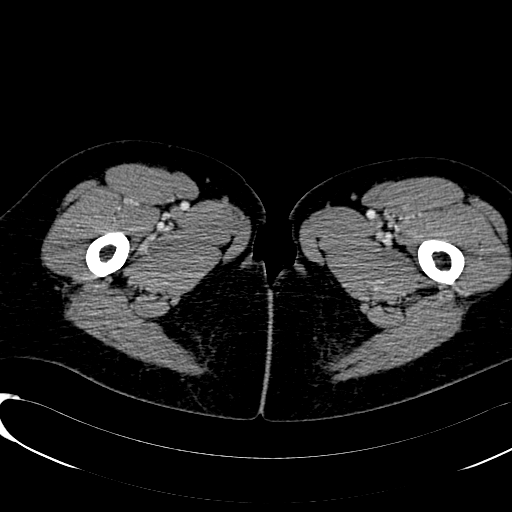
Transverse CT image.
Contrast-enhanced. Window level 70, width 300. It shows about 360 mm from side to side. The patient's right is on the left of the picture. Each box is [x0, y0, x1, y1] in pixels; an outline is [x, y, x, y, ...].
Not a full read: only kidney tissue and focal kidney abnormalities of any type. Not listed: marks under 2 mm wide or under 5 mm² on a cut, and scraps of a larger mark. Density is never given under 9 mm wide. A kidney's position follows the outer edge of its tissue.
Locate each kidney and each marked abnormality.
This slice is roughly 25 cm below the level of the kidneys and shows no kidney.